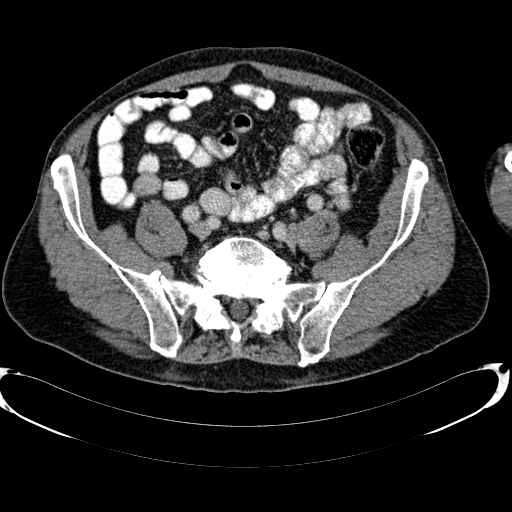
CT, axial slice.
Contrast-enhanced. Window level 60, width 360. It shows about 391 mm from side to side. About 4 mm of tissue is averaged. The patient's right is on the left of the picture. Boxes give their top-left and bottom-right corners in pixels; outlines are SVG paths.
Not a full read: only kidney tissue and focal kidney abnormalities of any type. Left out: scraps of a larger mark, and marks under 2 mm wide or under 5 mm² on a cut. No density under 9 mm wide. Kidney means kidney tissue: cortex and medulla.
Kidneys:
No kidney is on this slice, which lies about 6 cm below the level of the kidneys.